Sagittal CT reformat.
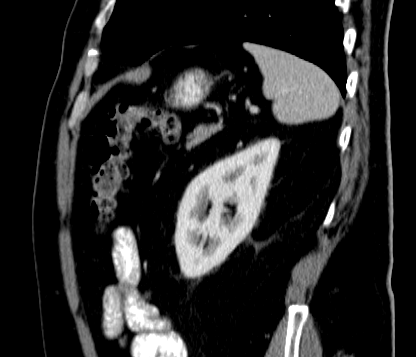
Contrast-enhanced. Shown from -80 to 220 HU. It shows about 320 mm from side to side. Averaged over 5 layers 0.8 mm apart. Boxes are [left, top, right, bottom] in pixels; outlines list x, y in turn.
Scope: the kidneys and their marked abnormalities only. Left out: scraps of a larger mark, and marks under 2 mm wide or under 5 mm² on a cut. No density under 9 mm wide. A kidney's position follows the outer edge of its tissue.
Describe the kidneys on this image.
Left kidney [174, 136, 282, 279].
No focal abnormality is marked in the left kidney on this image.